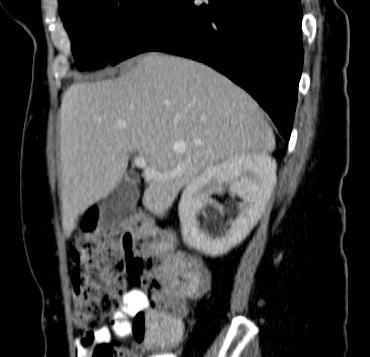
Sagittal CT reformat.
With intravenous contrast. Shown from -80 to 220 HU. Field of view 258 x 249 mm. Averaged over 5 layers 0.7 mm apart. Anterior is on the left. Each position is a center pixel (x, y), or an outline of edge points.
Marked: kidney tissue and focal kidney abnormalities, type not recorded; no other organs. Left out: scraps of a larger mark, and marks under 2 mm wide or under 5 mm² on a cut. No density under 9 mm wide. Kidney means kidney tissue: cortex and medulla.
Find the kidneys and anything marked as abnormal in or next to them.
Right kidney tissue: outline (248, 153) (263, 153) (265, 155) (271, 156) (276, 161) (276, 181) (272, 190) (271, 200) (263, 215) (252, 231) (239, 245) (220, 256) (207, 256) (202, 254) (188, 246) (185, 243) (182, 236) (179, 217) (179, 203) (183, 192) (186, 187) (207, 168) (219, 164) (234, 156).
No lesion is recorded in the right kidney on this cut.